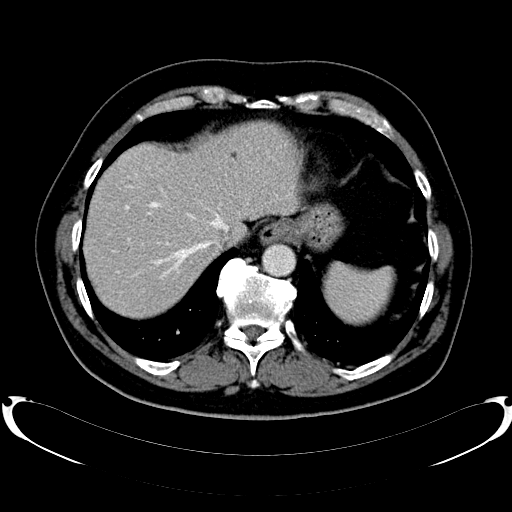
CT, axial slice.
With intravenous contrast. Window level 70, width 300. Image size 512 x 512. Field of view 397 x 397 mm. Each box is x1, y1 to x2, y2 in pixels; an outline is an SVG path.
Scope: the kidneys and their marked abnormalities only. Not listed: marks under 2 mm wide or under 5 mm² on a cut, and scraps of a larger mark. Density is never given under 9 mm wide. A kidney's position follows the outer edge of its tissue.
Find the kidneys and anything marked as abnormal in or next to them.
The slice lies above the level of the kidneys, by roughly 6 cm; no kidney tissue is cut.